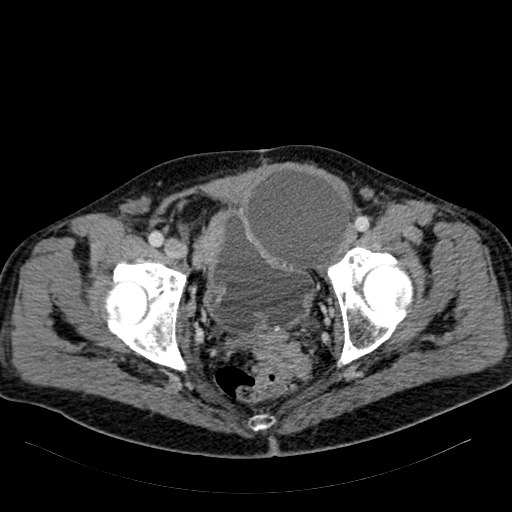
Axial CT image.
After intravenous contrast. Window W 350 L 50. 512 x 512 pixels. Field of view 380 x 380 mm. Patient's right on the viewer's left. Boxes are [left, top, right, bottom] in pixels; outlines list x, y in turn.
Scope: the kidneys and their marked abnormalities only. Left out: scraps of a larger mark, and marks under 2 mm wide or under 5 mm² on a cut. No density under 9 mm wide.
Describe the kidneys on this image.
The slice lies below the level of the kidneys, by roughly 15 cm; no kidney tissue is cut.